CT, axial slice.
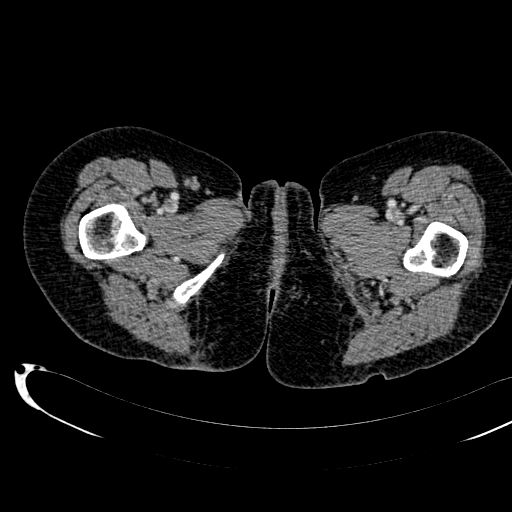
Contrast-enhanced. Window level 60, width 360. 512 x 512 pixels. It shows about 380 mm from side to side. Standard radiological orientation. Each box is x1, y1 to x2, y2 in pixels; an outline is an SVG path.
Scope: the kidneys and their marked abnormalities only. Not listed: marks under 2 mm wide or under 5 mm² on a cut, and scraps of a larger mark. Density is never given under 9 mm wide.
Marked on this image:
The slice lies below the level of the kidneys, by roughly 27 cm; no kidney tissue is cut.